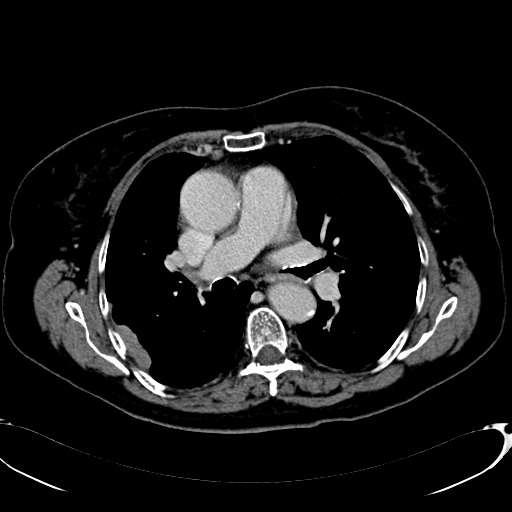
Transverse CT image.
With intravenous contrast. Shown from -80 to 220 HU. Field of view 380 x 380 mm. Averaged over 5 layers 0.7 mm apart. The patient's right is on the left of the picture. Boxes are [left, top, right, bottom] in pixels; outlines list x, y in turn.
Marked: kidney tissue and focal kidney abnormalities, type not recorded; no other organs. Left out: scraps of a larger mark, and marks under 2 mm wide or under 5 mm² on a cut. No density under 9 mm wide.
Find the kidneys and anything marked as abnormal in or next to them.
No kidney is on this slice, which lies roughly 15 cm above the level of the kidneys.